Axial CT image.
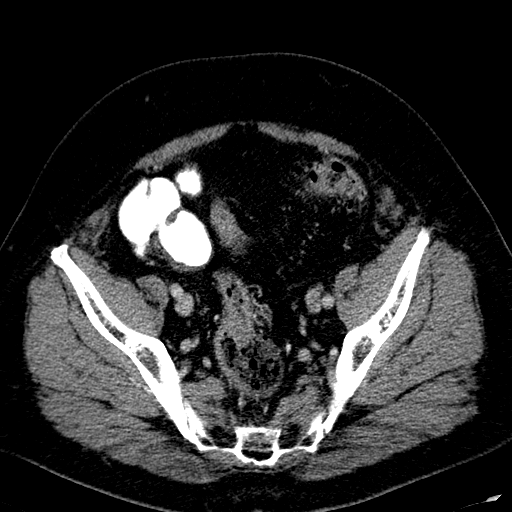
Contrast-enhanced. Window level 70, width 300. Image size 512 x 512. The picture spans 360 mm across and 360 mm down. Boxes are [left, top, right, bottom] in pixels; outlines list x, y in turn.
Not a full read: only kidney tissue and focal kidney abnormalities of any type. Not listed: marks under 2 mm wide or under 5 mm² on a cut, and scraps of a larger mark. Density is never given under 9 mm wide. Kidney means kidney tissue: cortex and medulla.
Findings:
The slice lies below the level of the kidneys, by about 12 cm; no kidney tissue is cut.